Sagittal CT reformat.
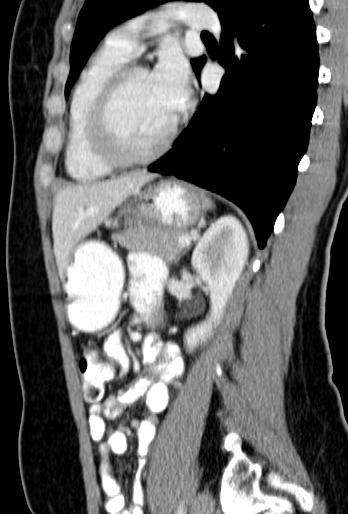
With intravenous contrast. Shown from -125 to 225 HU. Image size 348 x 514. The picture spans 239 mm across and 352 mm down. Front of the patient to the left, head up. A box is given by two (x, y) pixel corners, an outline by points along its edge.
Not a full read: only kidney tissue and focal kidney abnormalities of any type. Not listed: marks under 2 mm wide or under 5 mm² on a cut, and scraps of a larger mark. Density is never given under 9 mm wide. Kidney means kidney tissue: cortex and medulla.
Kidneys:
The left renal parenchyma is at (182, 212)-(251, 356).